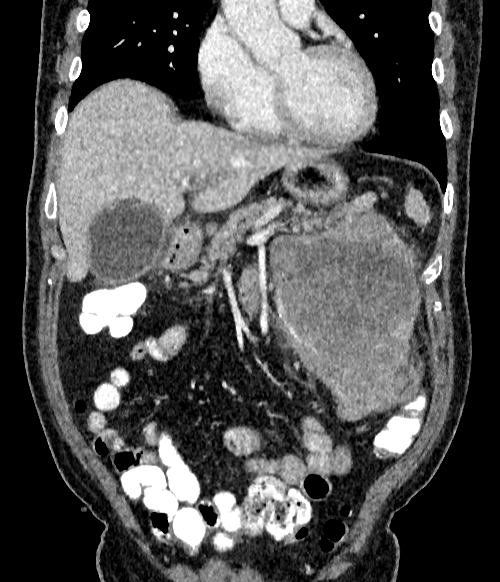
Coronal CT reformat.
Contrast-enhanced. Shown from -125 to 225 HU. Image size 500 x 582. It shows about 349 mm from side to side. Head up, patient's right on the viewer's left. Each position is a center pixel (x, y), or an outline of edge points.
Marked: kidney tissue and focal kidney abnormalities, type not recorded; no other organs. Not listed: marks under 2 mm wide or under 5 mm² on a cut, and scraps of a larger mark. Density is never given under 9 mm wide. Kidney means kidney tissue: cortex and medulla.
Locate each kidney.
No right kidney on this image. On the left, this cut meets only the lesion; it joins the kidney tissue on other slices.
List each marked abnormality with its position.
- The left kidney has a lesion of 14.7 x 11.5 cm, outline (361, 214) (371, 215) (374, 218) (385, 218) (388, 221) (388, 225) (400, 237) (402, 242) (414, 255) (416, 284) (419, 293) (419, 313) (414, 327) (413, 343) (415, 358) (417, 362) (415, 373) (418, 375) (418, 378) (415, 384) (416, 390) (412, 393) (412, 395) (414, 397) (413, 400) (410, 400) (406, 403) (397, 404) (395, 407) (371, 415) (361, 416) (348, 421) (341, 418) (338, 400) (329, 387) (301, 365) (295, 355) (292, 346) (281, 333) (279, 323) (276, 318) (277, 313) (273, 300) (272, 291) (275, 288) (275, 287) (271, 285) (269, 253) (272, 242) (278, 238) (282, 238) (287, 235) (321, 234) (342, 223) (345, 218) (352, 215); average density 60 HU.